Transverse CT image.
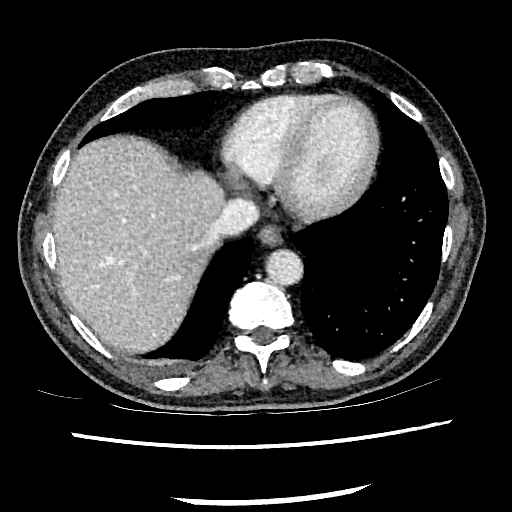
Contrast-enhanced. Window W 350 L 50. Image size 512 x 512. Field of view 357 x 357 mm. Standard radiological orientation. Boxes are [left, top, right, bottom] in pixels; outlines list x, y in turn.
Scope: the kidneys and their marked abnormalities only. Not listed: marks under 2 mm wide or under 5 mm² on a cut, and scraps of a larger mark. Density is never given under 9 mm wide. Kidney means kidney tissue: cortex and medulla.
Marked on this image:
The slice lies above the level of the kidneys, by roughly 5 cm; no kidney tissue is cut.